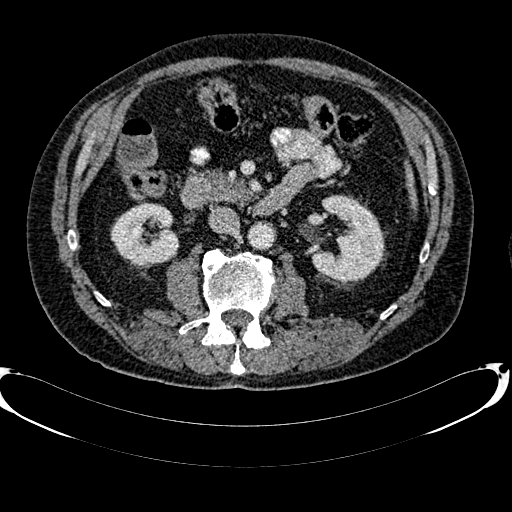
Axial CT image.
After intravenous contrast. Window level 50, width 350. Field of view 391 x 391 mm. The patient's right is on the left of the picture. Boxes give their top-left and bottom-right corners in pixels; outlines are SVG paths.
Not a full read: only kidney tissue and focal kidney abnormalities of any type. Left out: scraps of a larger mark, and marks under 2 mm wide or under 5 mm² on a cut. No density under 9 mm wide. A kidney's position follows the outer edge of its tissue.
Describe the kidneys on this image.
Right kidney x1=111 y1=201 x2=181 y2=268. Left kidney tissue: x1=311 y1=194 x2=386 y2=284, at the level of its mid portion.
No focal abnormality is marked in either kidney on this image.